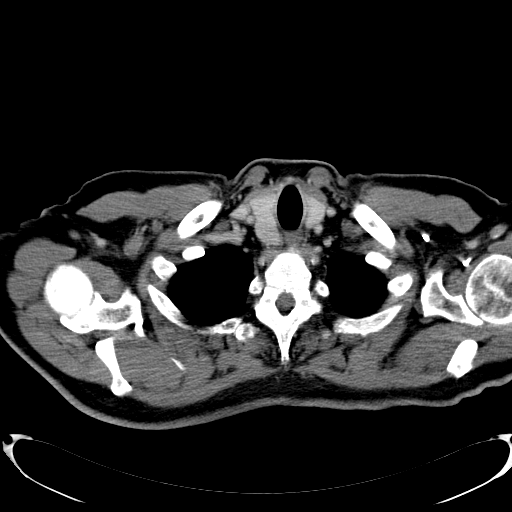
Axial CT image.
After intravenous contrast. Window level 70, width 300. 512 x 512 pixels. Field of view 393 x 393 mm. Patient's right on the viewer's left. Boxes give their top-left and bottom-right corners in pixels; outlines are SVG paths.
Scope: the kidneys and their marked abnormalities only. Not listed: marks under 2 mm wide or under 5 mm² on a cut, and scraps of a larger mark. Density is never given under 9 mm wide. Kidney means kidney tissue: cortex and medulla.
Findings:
The slice lies above the level of the kidneys, by about 28 cm; no kidney tissue is cut.